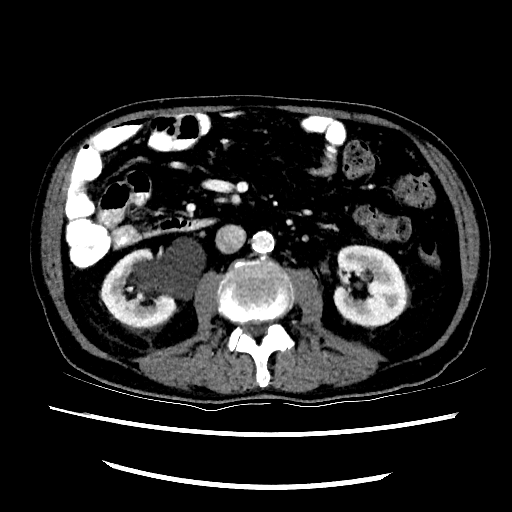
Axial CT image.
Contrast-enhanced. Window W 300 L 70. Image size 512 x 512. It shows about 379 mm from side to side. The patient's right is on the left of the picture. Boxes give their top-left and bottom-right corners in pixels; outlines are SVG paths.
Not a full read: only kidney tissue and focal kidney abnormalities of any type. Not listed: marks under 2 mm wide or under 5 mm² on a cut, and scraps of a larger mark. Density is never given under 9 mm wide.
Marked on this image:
Right kidney tissue: x1=99 y1=247 x2=176 y2=330. The left renal parenchyma is at x1=332 y1=243 x2=409 y2=329.
No lesion is recorded in either kidney on this cut.